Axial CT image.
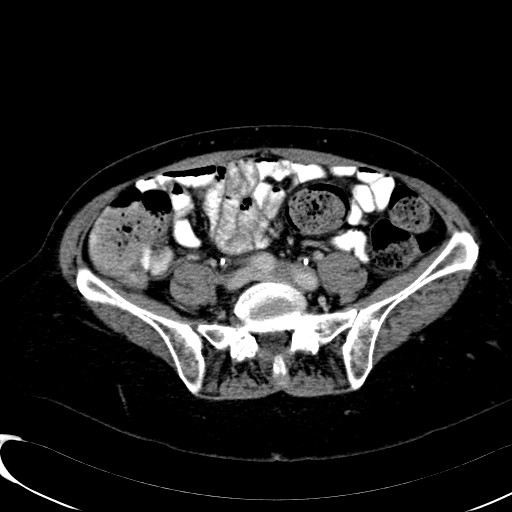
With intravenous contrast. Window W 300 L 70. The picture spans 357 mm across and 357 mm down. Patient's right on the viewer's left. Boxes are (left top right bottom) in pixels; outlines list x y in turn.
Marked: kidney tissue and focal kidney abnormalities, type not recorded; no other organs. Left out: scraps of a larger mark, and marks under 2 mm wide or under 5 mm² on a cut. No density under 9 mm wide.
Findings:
The slice lies below the level of the kidneys, by about 6 cm; no kidney tissue is cut.